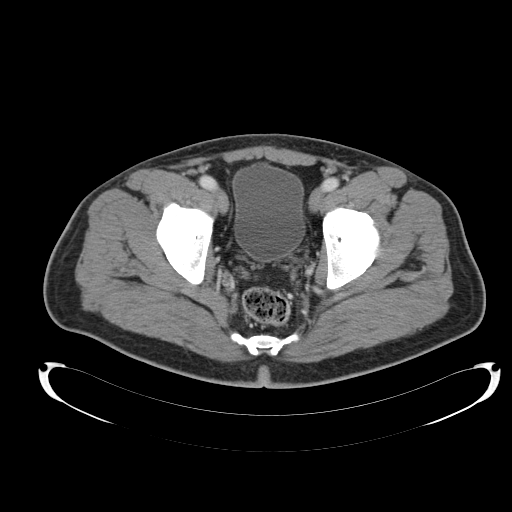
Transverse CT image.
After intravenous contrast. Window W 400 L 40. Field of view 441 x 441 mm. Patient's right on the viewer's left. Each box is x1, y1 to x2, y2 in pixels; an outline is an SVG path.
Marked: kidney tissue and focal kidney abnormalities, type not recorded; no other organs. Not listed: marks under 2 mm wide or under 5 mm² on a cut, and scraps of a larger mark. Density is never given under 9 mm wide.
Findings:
The slice lies below the level of the kidneys, by roughly 14 cm; no kidney tissue is cut.